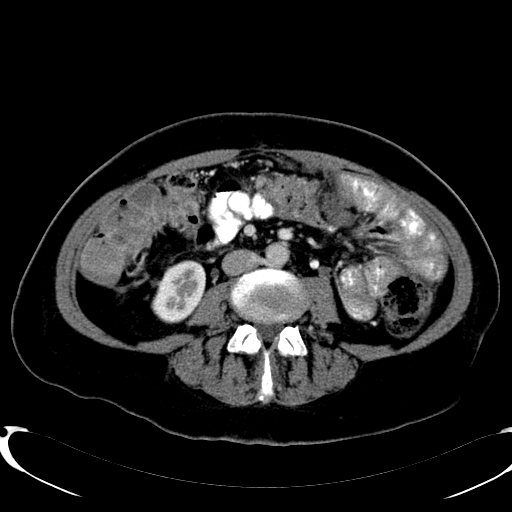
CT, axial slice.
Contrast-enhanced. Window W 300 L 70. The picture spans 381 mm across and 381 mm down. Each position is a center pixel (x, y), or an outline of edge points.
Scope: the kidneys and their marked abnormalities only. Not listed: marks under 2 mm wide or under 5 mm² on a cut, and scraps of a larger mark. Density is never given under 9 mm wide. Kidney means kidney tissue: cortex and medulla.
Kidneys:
Right kidney tissue: outline (185, 261) (199, 262) (202, 265) (204, 272) (206, 273) (206, 288) (204, 289) (203, 296) (200, 299) (199, 304) (195, 307) (195, 309) (187, 318) (178, 321) (177, 323) (165, 323) (156, 315) (155, 311) (153, 310) (153, 300) (155, 299) (157, 290) (159, 289) (160, 281) (163, 279) (169, 267), cut through its lower pole. No left kidney on this image.
No focal abnormality is recorded in the right kidney on this cut.